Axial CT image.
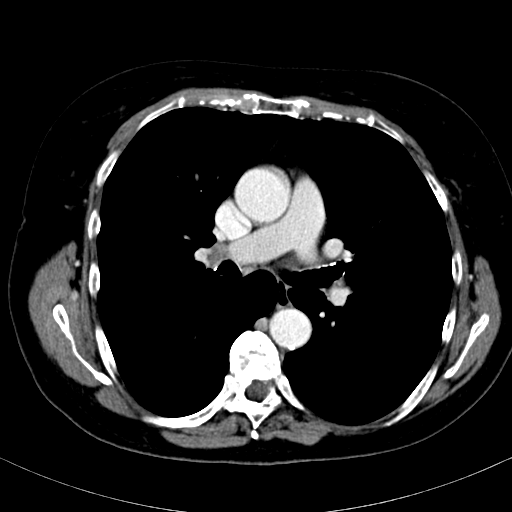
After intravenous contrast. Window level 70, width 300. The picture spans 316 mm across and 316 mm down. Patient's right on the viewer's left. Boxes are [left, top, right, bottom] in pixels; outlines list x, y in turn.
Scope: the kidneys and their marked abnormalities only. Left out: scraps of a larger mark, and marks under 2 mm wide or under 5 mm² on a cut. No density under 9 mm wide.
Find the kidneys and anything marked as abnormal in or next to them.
This slice is roughly 8 cm above the level of the kidneys and shows no kidney.